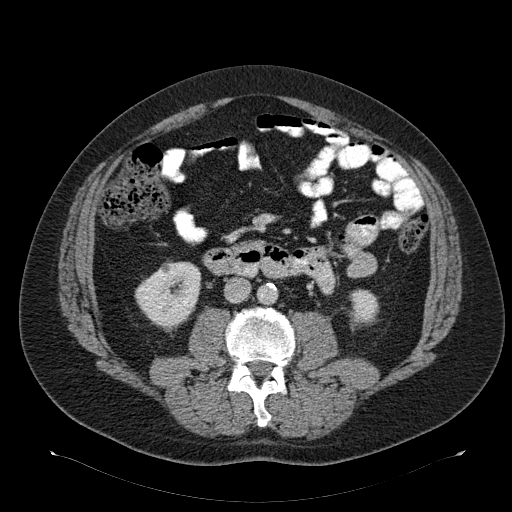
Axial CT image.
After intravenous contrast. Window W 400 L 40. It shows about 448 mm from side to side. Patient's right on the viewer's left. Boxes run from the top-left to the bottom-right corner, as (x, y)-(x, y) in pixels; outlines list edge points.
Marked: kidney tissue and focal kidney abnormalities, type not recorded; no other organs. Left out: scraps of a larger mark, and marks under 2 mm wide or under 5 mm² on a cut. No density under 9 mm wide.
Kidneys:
Right kidney tissue: outline (177, 262) (190, 262) (198, 270) (200, 273) (200, 292) (193, 310) (186, 319) (174, 327) (166, 327) (154, 322) (143, 310) (137, 299) (137, 289) (143, 282) (149, 279) (153, 274) (159, 270) (166, 273) (170, 269) (170, 264); the slice crosses its lower third. Left kidney (351, 290)-(378, 324), at the level of its lower third.
The right kidney has a lesion of 9 x 9 mm, anterior part, at (160, 262)-(172, 274). 6 x 4 mm lesion of the right kidney, posterior part, at (161, 306)-(169, 313).
No lesion is recorded in the left kidney on this cut.
Impression: two marked lesions on this image, the largest 9 x 9 mm on the right.